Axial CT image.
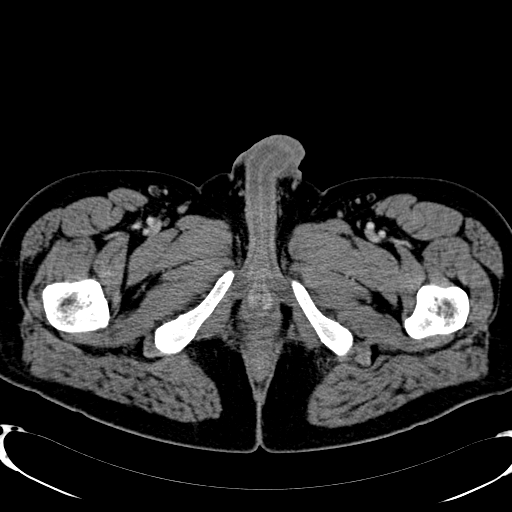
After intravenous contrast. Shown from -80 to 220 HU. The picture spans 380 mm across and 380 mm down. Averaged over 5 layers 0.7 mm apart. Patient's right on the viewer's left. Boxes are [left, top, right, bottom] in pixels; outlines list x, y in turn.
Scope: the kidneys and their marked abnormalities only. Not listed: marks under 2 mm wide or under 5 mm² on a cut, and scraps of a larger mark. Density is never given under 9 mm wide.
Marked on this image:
The slice lies below the level of the kidneys, by about 28 cm; no kidney tissue is cut.